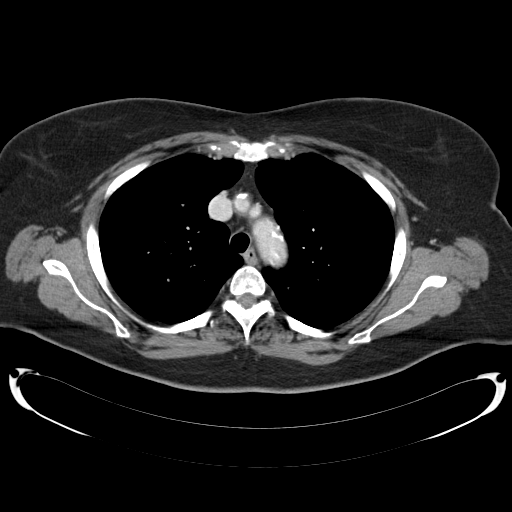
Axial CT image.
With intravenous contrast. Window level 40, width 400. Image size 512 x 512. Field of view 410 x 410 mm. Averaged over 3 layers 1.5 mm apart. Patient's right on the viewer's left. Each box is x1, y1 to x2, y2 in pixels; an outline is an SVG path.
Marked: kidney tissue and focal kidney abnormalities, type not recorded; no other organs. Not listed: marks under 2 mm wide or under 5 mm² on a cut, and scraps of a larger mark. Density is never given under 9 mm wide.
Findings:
The slice lies above the level of the kidney, by roughly 26 cm; no kidney tissue is cut.